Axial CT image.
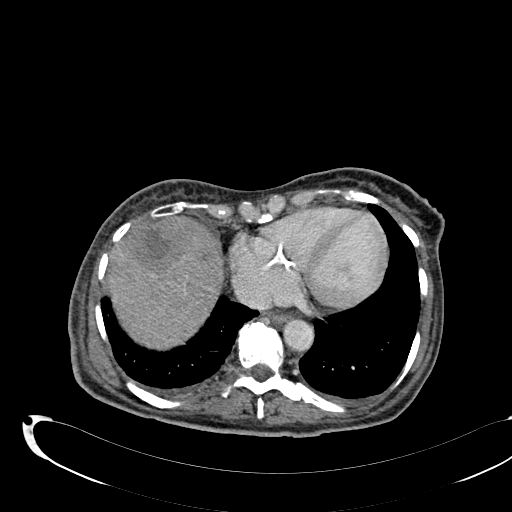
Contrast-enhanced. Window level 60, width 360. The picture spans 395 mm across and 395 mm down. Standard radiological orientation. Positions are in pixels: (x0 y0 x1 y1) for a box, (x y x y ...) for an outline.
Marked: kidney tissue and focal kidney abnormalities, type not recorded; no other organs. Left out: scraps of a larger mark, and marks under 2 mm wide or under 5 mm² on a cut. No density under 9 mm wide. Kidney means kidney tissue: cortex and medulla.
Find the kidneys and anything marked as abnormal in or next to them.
This slice is roughly 5 cm above the level of the kidneys and shows no kidney.